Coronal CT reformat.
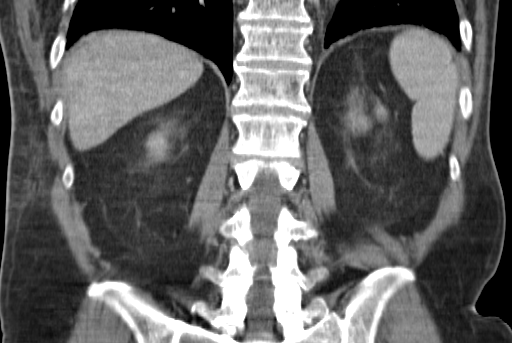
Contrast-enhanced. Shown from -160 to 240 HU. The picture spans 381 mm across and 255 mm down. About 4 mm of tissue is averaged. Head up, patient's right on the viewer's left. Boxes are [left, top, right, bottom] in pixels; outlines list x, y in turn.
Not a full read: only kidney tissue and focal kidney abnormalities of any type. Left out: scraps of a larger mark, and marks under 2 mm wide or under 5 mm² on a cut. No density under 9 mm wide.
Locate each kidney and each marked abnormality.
Right kidney tissue: [145, 131, 170, 163]. Left kidney tissue: [346, 109, 373, 131].
No focal lesion is recorded in either kidney on this cut.